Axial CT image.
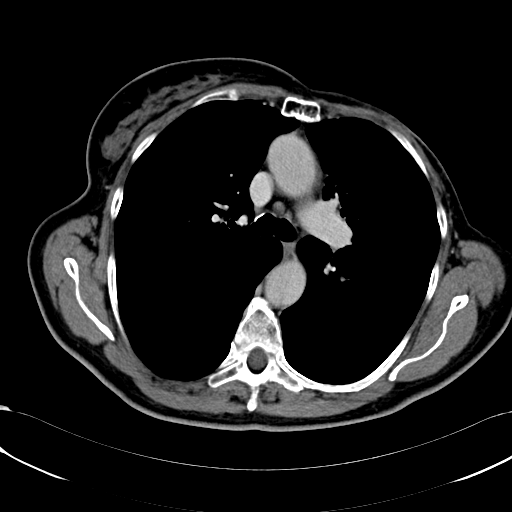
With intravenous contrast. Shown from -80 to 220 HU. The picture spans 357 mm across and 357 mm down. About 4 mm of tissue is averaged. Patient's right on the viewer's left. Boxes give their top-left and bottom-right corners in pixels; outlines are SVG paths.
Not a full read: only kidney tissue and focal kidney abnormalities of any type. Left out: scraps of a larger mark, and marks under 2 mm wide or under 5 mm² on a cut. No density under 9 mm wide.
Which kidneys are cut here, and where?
This slice is roughly 19 cm above the level of the kidneys and shows no kidney.
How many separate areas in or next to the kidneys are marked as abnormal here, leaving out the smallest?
None.